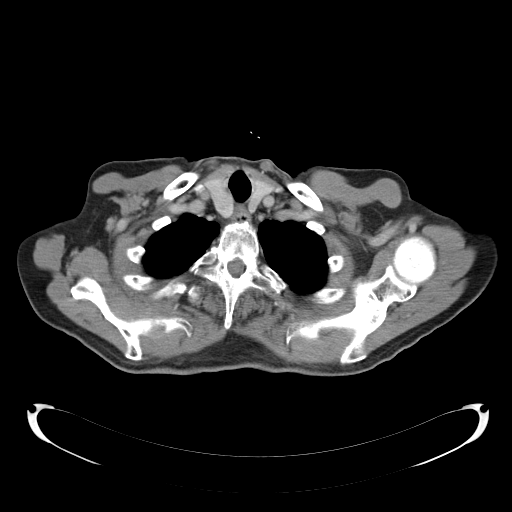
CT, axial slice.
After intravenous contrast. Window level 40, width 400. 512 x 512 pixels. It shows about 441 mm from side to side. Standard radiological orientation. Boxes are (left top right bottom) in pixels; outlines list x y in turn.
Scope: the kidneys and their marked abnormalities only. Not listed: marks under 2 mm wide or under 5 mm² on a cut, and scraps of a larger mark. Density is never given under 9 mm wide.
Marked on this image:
This slice is about 25 cm above the level of the kidneys and shows no kidney.